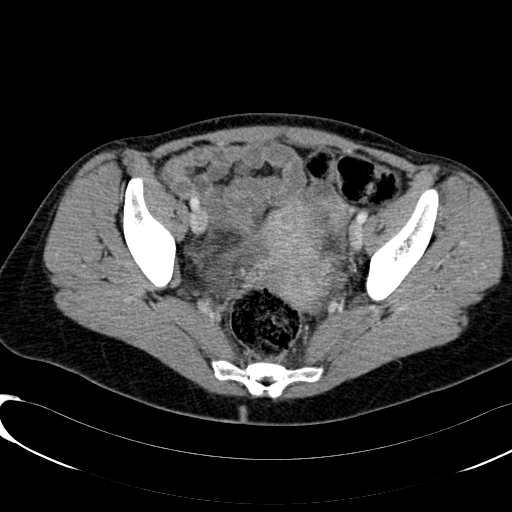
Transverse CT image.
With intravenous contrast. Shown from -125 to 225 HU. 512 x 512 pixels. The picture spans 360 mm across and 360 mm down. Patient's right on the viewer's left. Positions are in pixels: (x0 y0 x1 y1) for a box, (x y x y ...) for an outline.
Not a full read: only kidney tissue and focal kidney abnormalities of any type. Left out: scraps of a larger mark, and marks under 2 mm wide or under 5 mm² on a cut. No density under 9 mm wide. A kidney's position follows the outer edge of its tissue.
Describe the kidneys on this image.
No kidney is on this slice, which lies about 12 cm below the level of the kidneys.